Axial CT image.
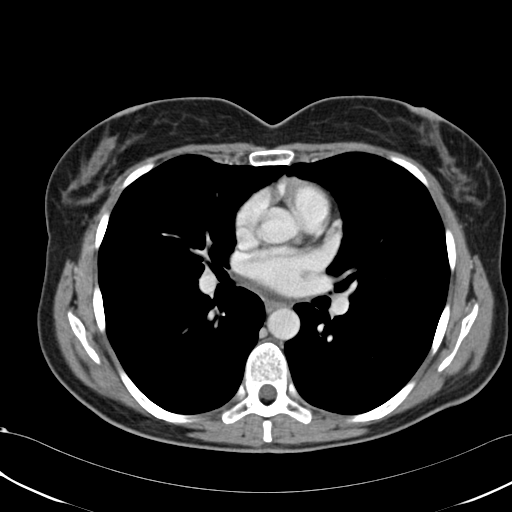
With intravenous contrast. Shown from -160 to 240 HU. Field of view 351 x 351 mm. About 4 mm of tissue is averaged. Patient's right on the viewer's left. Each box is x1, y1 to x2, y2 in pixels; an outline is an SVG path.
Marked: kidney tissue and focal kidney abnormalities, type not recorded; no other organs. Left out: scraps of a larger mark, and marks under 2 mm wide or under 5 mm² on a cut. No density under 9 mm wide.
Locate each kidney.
No kidney is on this slice, which lies about 11 cm above the level of the kidneys.
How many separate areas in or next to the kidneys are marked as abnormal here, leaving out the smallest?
None.